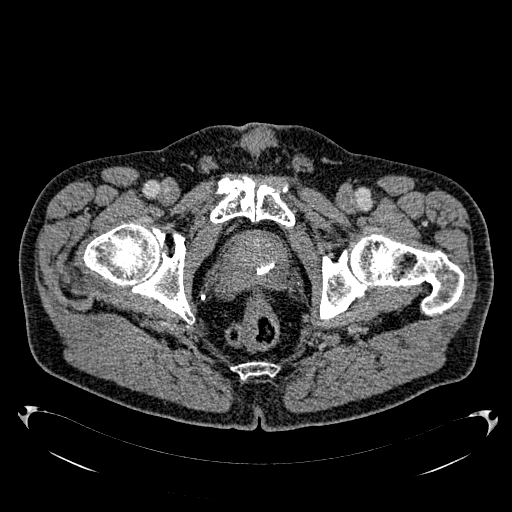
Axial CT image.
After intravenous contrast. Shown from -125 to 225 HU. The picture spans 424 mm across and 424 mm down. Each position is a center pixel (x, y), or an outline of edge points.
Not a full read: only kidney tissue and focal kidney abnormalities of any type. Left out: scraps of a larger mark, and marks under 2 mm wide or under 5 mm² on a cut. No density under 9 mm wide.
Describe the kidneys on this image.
This slice is roughly 19 cm below the level of the kidney and shows no kidney.